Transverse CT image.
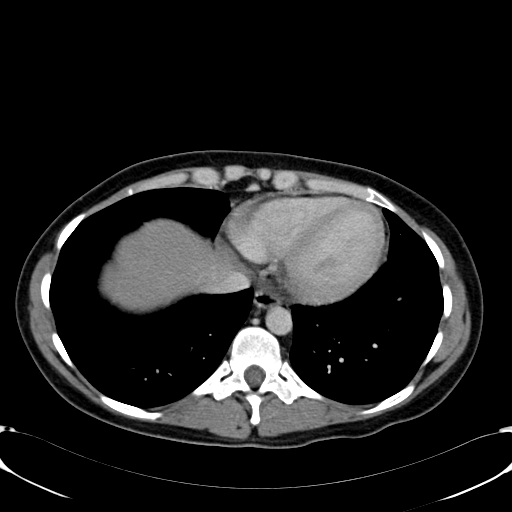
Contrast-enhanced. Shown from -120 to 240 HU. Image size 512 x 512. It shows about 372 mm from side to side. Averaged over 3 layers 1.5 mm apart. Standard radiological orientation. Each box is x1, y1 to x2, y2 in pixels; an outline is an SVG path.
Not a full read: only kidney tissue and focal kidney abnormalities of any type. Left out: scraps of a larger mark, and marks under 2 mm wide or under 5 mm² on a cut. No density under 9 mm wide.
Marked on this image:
No kidney is on this slice, which lies roughly 3 cm above the level of the kidneys.